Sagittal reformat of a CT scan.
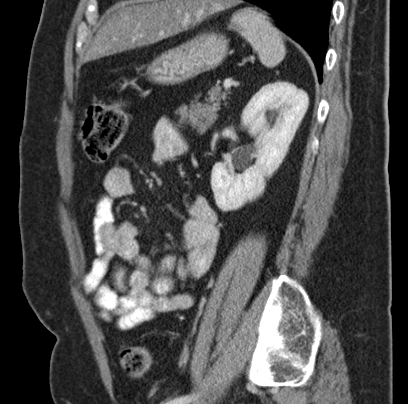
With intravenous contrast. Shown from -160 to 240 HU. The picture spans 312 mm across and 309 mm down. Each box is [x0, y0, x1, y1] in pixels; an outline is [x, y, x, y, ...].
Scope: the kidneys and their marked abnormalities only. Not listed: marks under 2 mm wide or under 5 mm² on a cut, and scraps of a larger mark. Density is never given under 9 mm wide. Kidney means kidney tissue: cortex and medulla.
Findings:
Left kidney tissue: outline [275, 82, 287, 82, 298, 89, 304, 91, 309, 97, 307, 110, 293, 136, 286, 154, 278, 167, 266, 180, 262, 191, 256, 197, 246, 202, 240, 207, 234, 210, 223, 210, 217, 205, 214, 199, 213, 190, 211, 187, 212, 169, 216, 163, 222, 162, 232, 169, 235, 174, 241, 174, 255, 162, 259, 144, 264, 137, 265, 133, 263, 131, 257, 133, 253, 131, 243, 121, 243, 112, 250, 100, 261, 88].
No focal abnormality is marked in the left kidney on this image.